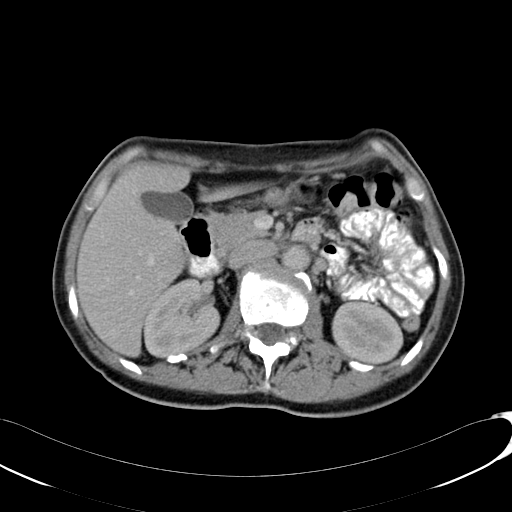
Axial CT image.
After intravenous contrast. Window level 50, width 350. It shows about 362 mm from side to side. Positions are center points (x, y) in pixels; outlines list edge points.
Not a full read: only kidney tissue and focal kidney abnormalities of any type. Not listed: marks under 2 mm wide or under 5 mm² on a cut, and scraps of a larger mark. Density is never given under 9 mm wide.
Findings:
Right kidney tissue: outline (185, 280) (197, 280) (199, 281) (199, 285) (204, 289) (200, 298) (192, 303) (191, 307) (188, 309) (187, 311) (189, 313) (192, 313) (199, 307) (213, 305) (214, 307) (212, 308) (218, 310) (218, 314) (220, 315) (220, 323) (209, 339) (199, 348) (183, 354) (168, 355) (162, 358) (154, 357) (149, 352) (145, 344) (146, 319) (156, 302) (171, 287); the slice crosses its middle third. Left kidney tissue: outline (349, 302) (363, 302) (377, 305) (383, 308) (384, 310) (388, 311) (395, 318) (403, 335) (403, 344) (394, 359) (386, 363) (369, 363) (349, 355) (339, 347) (333, 338) (333, 320) (339, 307), at the level of its lower third.
No abnormality is recorded in either kidney on this cut.